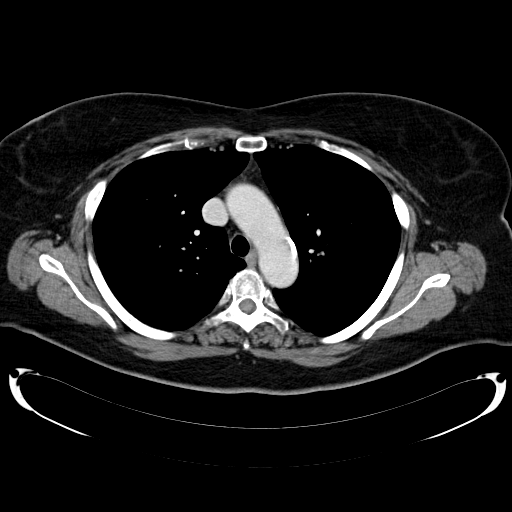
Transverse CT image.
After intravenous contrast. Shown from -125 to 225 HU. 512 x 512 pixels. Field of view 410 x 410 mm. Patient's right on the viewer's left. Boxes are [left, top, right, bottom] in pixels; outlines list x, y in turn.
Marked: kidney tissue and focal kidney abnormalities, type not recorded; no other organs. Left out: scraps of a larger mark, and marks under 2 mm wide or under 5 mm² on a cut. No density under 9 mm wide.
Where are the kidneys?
This slice is about 24 cm above the level of the kidney and shows no kidney.
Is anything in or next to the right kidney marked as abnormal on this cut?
No.
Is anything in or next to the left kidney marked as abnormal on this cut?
No.